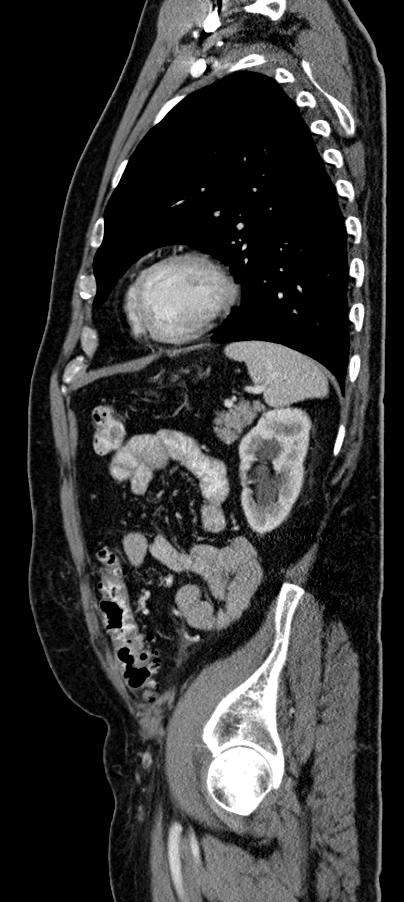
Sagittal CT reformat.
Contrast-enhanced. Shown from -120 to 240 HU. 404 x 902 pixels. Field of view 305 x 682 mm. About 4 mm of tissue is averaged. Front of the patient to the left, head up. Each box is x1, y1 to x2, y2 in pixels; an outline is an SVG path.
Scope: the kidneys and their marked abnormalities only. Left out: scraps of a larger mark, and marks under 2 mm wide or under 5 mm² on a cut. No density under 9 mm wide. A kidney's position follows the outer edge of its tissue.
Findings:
Left kidney tissue: outline M276 408H296L306 414L310 423L309 444L304 464V479L301 491L296 502L287 518L279 526L266 534L259 535L253 531L248 524L242 506L243 483L240 475L239 449L242 440L246 434L255 426L258 420L265 413Z.
The left kidney shows no marked abnormality here.